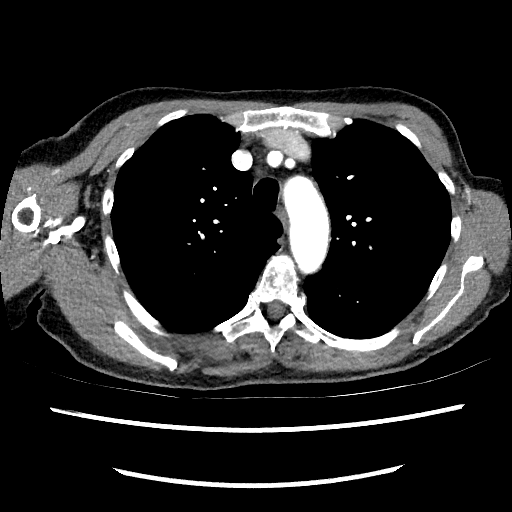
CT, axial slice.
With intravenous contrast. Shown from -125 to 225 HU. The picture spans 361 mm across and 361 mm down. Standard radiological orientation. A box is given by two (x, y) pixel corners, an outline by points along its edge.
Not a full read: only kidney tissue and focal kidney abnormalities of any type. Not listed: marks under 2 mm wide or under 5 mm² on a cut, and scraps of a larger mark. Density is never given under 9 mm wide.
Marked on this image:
No kidney is on this slice, which lies roughly 16 cm above the level of the kidneys.